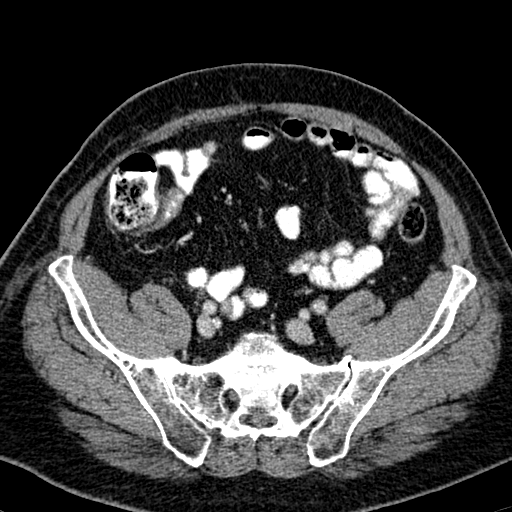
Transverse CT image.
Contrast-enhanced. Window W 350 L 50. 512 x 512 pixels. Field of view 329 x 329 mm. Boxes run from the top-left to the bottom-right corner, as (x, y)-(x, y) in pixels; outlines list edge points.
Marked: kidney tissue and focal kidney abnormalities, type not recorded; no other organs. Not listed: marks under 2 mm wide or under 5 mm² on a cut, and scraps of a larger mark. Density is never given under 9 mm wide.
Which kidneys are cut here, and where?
The slice lies below the level of the kidneys, by roughly 7 cm; no kidney tissue is cut.
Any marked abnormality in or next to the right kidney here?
No.
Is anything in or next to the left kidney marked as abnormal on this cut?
No.